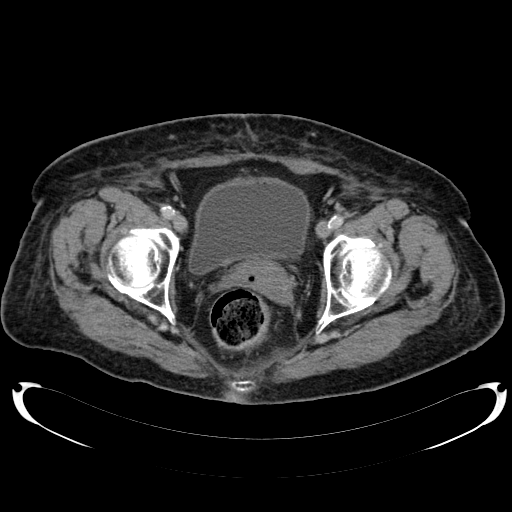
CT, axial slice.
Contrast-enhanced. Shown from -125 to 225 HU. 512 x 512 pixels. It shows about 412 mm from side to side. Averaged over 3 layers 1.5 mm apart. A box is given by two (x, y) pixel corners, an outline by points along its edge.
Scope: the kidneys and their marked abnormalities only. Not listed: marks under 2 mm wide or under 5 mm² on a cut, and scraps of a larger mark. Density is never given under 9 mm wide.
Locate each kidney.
This slice is roughly 15 cm below the level of the kidneys and shows no kidney.
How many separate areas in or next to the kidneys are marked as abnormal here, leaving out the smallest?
None.